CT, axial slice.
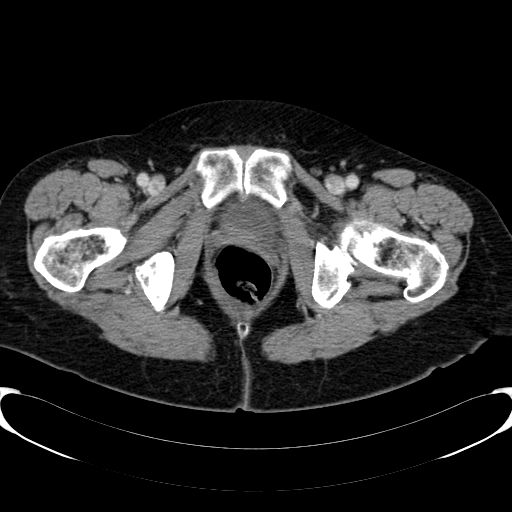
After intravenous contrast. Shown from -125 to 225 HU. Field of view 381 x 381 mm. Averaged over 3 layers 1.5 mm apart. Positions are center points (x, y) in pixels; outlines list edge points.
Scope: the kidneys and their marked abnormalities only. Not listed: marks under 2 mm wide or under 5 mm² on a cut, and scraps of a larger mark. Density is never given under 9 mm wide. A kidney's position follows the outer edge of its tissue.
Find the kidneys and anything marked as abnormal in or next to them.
The slice lies below the level of the kidneys, by roughly 16 cm; no kidney tissue is cut.